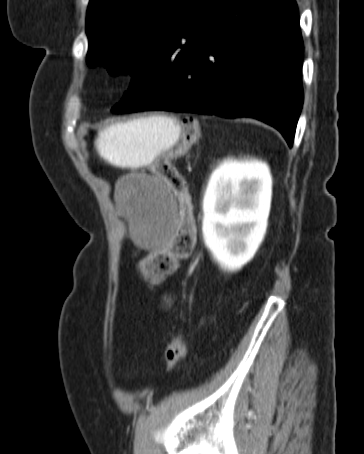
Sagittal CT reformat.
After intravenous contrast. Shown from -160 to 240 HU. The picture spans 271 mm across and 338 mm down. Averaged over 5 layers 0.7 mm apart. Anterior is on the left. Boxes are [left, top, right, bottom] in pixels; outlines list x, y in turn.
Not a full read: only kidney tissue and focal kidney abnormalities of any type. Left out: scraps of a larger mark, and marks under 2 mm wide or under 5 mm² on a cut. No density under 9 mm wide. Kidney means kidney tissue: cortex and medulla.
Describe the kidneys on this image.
Left kidney [200, 157, 275, 274].
The left kidney shows no marked focal abnormality here.